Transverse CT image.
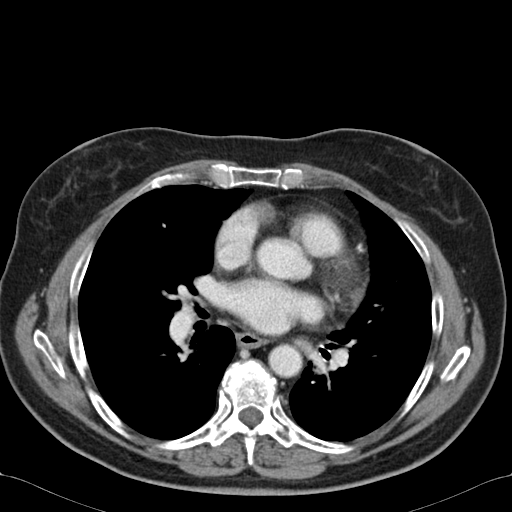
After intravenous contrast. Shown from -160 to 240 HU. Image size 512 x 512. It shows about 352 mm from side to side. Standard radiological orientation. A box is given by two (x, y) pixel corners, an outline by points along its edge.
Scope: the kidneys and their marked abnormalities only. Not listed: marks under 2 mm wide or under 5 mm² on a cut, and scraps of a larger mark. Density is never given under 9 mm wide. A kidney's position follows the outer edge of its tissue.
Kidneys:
This slice is about 13 cm above the level of the kidney and shows no kidney.